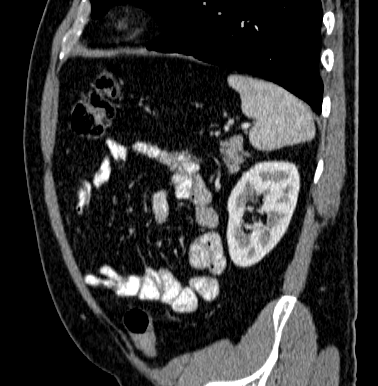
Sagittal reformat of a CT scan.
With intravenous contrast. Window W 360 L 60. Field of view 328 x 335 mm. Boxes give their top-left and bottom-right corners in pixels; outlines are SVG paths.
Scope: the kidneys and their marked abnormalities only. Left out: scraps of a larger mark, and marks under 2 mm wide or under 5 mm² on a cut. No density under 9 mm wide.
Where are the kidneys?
Left kidney tissue: x1=225 y1=159 x2=302 y2=270.
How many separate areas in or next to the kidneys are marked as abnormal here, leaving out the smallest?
None.
The left kidney shows no marked abnormality here.